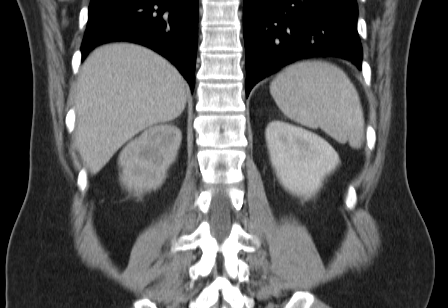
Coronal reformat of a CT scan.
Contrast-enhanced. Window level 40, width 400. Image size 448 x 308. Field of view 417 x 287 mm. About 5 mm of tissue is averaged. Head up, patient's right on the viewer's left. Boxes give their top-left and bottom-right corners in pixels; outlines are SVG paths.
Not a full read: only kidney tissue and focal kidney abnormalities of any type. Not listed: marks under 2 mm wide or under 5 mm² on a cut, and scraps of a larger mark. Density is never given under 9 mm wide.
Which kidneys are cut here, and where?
Right kidney tissue: outline M158 124H171L179 130L180 141L176 156L172 165L166 172L163 181L157 188L150 190L144 195H131L124 188V176L119 159L129 144L145 131L151 129Z. Left kidney tissue: outline M273 121L288 122L295 126H299L309 132H312L325 140L337 153V163L335 168L323 180L316 196L313 198H303L296 196L294 193L287 189L278 178L269 153L266 137V128Z.
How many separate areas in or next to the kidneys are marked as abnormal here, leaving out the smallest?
None.
No abnormality is recorded in either kidney on this cut.